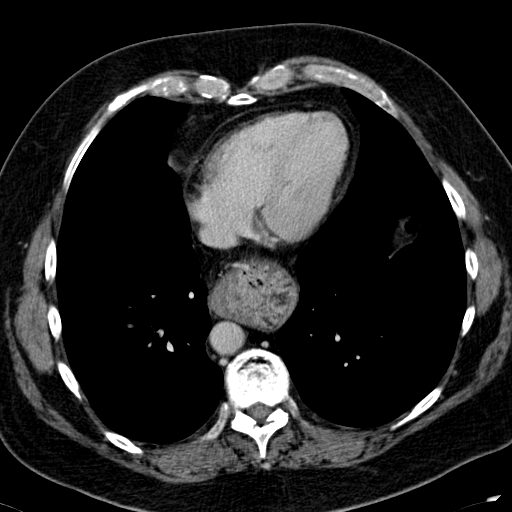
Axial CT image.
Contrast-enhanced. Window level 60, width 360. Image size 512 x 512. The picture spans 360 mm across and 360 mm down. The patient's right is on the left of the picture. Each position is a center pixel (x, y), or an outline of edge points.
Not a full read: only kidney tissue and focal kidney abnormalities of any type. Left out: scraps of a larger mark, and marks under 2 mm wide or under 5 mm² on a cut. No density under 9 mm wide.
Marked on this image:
This slice is about 8 cm above the level of the kidneys and shows no kidney.